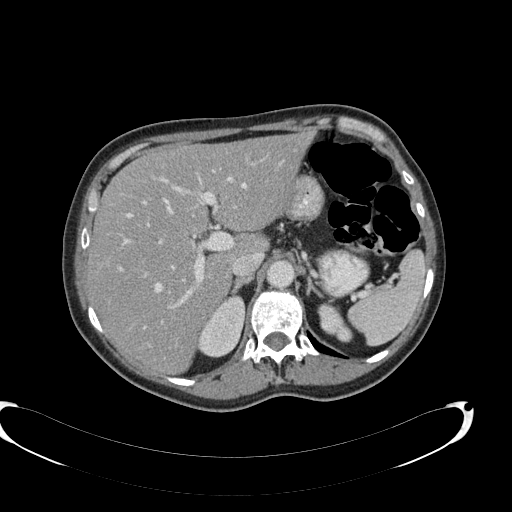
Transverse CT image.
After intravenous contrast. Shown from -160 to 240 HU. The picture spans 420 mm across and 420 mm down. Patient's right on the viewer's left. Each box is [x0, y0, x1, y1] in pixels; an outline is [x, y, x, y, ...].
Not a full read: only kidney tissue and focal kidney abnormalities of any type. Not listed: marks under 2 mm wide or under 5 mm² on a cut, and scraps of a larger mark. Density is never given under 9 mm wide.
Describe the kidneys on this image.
Right kidney tissue: [198, 295, 247, 358], cut through its upper pole. Left kidney [316, 303, 353, 343], cut through its upper pole.
No focal abnormality is marked in either kidney on this image.